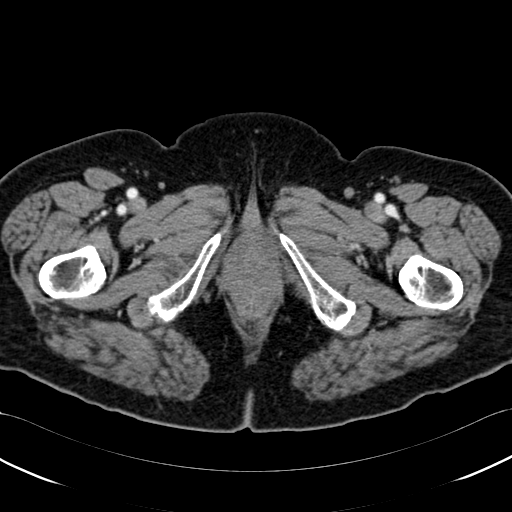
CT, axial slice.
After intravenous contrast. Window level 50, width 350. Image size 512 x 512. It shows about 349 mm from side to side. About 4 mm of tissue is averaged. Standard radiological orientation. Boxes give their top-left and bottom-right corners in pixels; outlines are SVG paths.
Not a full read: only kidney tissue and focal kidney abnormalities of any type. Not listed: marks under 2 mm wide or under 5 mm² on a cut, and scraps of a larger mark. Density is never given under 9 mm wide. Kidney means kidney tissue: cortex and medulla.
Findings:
This slice is about 21 cm below the level of the kidneys and shows no kidney.